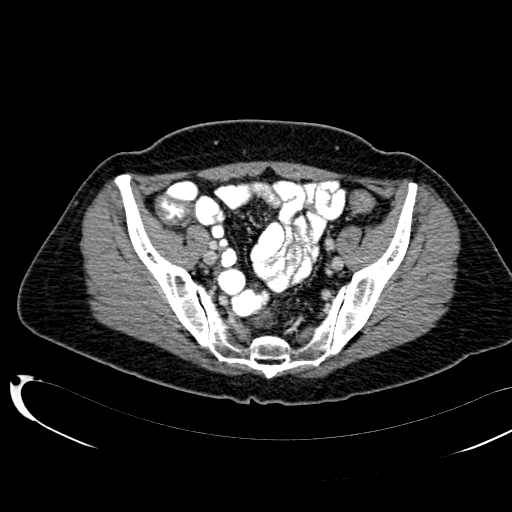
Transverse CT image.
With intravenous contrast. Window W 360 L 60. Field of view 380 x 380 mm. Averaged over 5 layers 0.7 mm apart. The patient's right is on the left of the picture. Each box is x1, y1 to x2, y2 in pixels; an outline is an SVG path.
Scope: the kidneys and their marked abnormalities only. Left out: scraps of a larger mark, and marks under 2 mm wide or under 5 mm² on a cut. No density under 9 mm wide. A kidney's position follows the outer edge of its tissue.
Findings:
The slice lies below the level of the kidneys, by about 10 cm; no kidney tissue is cut.